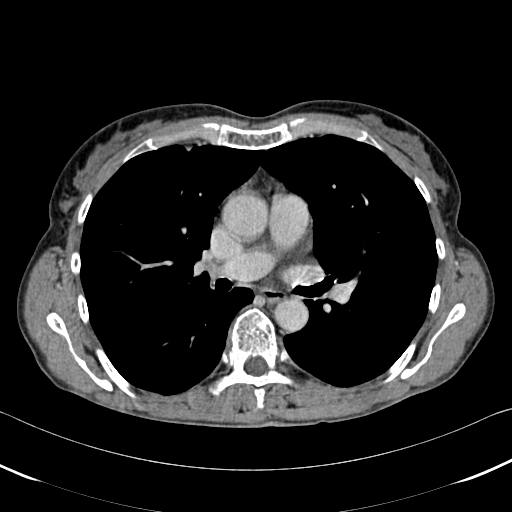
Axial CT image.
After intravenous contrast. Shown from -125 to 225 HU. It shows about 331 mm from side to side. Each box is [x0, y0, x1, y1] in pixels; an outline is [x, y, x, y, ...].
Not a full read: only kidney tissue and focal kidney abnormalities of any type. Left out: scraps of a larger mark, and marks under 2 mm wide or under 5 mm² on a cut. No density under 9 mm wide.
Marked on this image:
The slice lies above the level of the kidneys, by roughly 14 cm; no kidney tissue is cut.